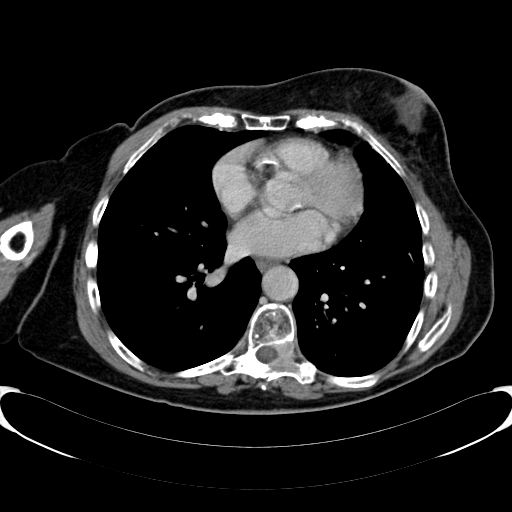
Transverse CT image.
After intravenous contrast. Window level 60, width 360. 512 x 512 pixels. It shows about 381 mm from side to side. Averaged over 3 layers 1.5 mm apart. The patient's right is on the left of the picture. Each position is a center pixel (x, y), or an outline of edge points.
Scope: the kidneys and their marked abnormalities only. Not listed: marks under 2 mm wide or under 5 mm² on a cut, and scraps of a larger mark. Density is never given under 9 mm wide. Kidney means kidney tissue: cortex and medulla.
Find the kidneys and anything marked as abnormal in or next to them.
No kidney is on this slice, which lies roughly 6 cm above the level of the kidneys.